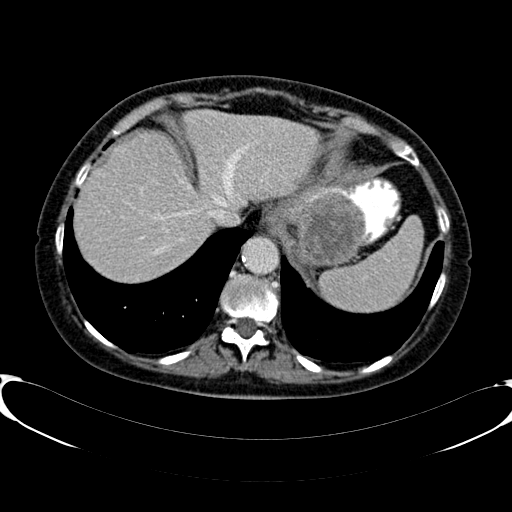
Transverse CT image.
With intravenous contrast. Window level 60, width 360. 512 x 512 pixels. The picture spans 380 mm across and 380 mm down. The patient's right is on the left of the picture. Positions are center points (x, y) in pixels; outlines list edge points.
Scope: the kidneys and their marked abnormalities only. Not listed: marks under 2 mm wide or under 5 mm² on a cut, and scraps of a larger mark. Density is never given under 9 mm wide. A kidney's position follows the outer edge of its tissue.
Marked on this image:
This slice is about 7 cm above the level of the kidney and shows no kidney.